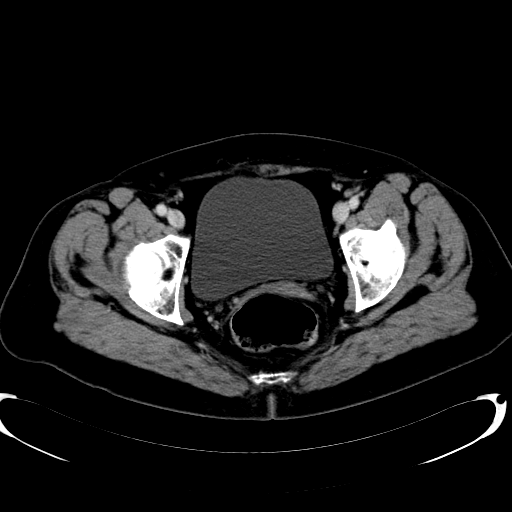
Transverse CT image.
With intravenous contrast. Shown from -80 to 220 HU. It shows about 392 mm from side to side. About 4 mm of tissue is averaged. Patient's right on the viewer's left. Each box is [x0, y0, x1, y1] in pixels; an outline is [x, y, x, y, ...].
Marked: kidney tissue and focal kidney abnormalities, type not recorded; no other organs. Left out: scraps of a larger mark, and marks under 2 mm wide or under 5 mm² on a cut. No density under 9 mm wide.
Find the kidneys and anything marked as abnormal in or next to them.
No kidney is on this slice, which lies about 15 cm below the level of the kidneys.